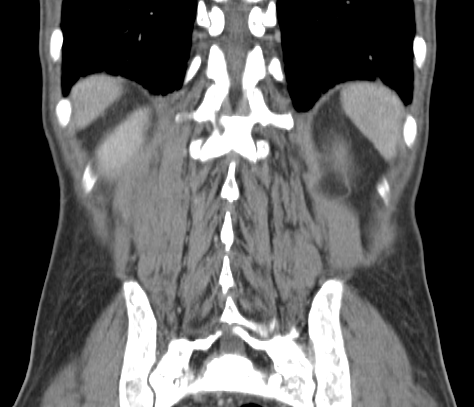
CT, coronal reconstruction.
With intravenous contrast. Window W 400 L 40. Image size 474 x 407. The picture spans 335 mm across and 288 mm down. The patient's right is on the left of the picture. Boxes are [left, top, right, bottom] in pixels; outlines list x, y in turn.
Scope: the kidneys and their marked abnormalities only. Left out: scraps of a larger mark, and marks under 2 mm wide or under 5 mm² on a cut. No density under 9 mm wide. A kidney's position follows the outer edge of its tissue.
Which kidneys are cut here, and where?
The right renal parenchyma is at [93, 105, 154, 178]. Left kidney [336, 147, 346, 165].
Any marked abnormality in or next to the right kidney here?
No. The right kidney shows no marked focal abnormality here.
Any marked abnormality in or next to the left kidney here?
No. No focal abnormality is marked in the left kidney on this image.